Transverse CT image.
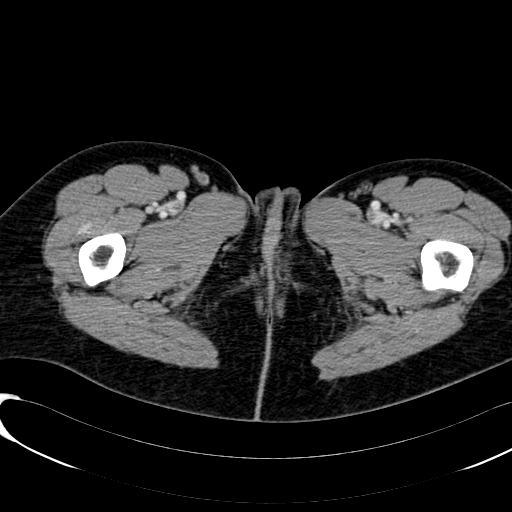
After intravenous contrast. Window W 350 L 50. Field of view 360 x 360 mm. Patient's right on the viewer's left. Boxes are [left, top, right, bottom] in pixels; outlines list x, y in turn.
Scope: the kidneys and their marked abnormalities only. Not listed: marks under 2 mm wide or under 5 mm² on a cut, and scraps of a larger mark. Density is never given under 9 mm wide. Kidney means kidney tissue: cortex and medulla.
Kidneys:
The slice lies below the level of the kidneys, by about 23 cm; no kidney tissue is cut.